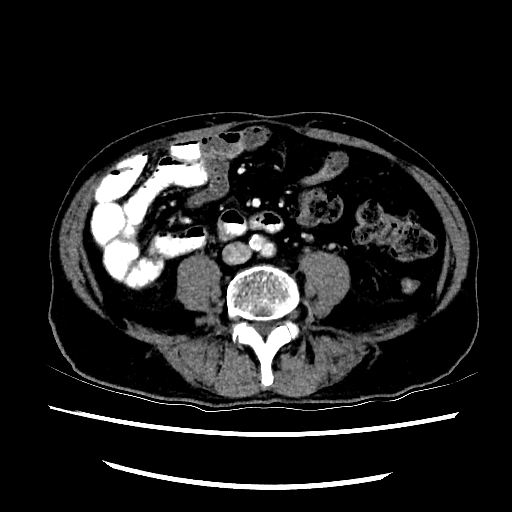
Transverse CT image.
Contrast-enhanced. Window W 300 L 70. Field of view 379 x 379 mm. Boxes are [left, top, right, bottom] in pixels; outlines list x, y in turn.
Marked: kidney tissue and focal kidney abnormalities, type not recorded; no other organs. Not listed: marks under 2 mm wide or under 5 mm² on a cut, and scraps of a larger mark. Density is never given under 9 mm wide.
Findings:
This slice is about 3 cm below the level of the kidneys and shows no kidney.